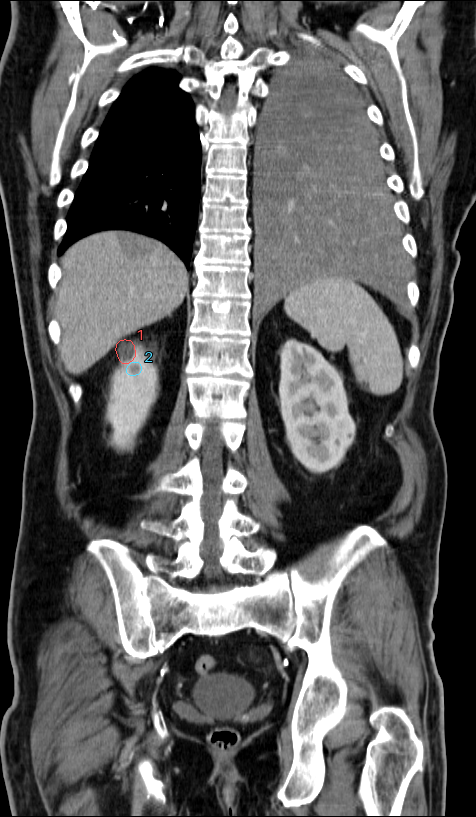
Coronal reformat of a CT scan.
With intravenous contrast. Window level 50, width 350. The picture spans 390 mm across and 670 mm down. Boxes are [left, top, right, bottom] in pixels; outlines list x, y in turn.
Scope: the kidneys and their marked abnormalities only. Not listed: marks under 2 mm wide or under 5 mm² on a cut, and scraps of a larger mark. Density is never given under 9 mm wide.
Right kidney tissue: outline [133, 344, 145, 344, 140, 349, 147, 359, 152, 362, 156, 373, 159, 375, 158, 395, 149, 410, 145, 422, 135, 436, 134, 442, 128, 448, 120, 448, 114, 442, 114, 429, 113, 426, 107, 420, 107, 411, 110, 398, 110, 391, 113, 385, 114, 374, 120, 367, 121, 363, 128, 362, 132, 359, 134, 355]. Left kidney tissue: outline [291, 338, 297, 342, 303, 342, 305, 344, 312, 346, 321, 353, 321, 355, 340, 373, 343, 379, 343, 386, 347, 395, 348, 410, 355, 424, 356, 432, 354, 436, 354, 441, 341, 463, 336, 468, 322, 474, 315, 474, 309, 471, 295, 457, 287, 439, 285, 423, 281, 414, 279, 392, 281, 377, 281, 350, 286, 342].
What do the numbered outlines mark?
1. The right kidney has a focal lesion of 1.7 x 1.4 cm, lateral upper pole, mean about 10 HU, near water density.
2. The right kidney has a focal lesion of 1.1 x 0.9 cm, upper pole, about 55 HU inside, darker than the nearby kidney tissue (about 125 HU).
Marked but not outlined on the picture:
Left renal focal lesion, at [334, 438, 340, 445]; smaller than 5 mm in this plane.
Focal lesion of the left kidney, at [346, 432, 354, 439]; smaller than 5 mm in this plane.